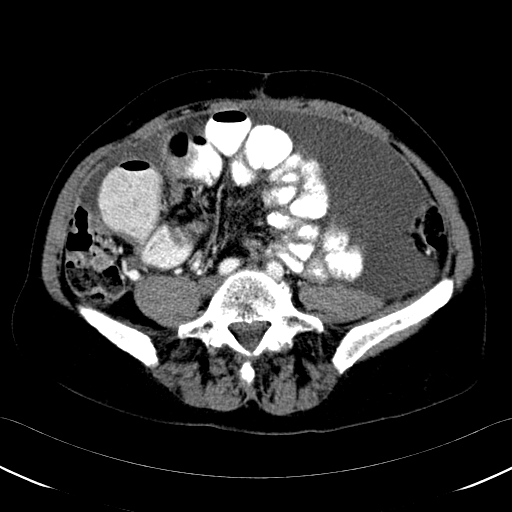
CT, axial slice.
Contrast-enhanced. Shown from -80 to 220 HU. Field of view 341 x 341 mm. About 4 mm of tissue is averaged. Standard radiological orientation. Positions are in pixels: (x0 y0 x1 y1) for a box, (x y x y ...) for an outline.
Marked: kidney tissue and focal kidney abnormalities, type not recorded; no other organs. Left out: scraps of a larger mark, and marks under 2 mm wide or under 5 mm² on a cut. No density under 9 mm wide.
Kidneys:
The slice lies below the level of the kidneys, by roughly 5 cm; no kidney tissue is cut.